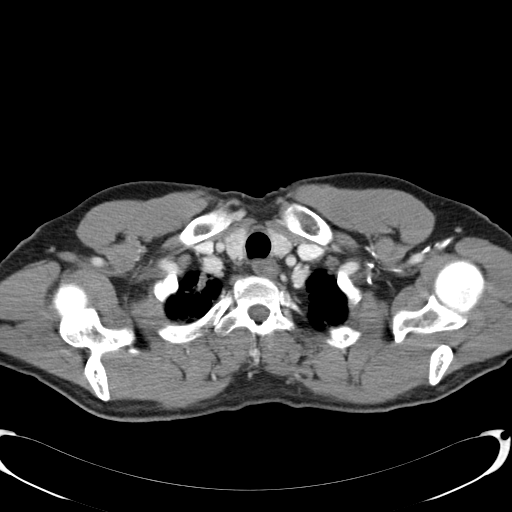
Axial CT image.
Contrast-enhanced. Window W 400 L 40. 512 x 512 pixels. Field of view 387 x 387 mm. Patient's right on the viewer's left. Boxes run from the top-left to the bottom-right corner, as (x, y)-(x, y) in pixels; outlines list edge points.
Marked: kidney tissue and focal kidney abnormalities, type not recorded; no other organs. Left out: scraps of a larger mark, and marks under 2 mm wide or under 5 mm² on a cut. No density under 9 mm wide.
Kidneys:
This slice is about 24 cm above the level of the kidney and shows no kidney.